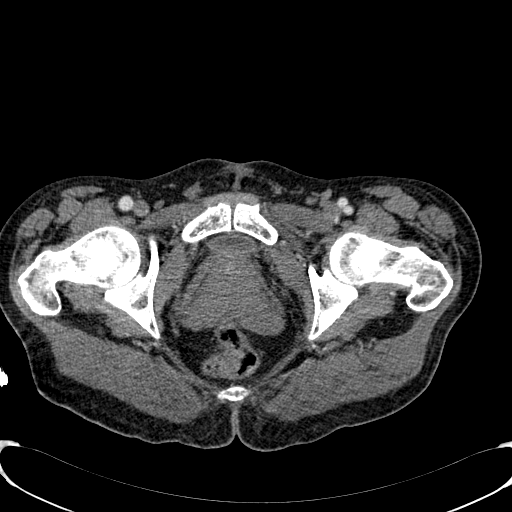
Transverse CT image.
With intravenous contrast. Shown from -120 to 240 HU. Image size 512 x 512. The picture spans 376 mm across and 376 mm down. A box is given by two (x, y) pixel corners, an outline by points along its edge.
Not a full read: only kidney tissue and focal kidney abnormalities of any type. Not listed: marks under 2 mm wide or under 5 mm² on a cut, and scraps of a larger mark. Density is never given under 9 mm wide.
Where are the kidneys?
The slice lies below the level of the kidneys, by about 18 cm; no kidney tissue is cut.
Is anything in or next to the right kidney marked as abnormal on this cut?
No.
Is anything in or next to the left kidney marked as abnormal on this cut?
No.